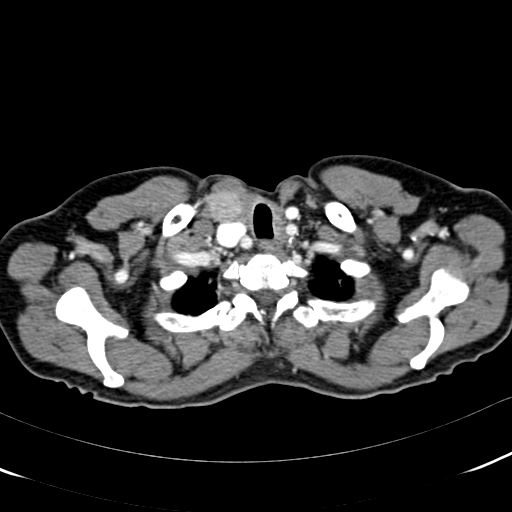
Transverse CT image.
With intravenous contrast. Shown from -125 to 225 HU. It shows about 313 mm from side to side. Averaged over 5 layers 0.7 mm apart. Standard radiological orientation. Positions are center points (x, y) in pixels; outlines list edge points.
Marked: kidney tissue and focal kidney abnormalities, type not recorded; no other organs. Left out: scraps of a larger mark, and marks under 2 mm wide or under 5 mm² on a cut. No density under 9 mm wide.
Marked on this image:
This slice is about 22 cm above the level of the kidneys and shows no kidney.